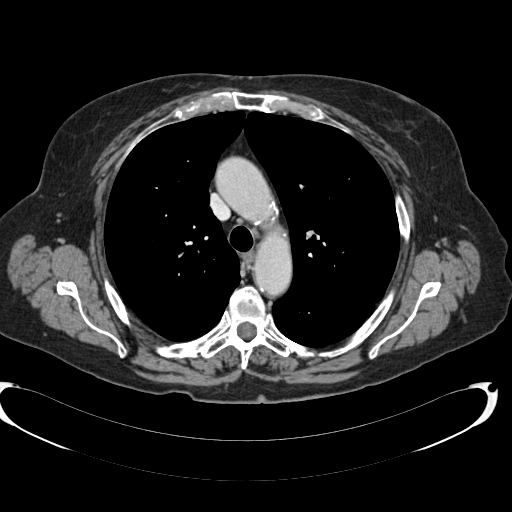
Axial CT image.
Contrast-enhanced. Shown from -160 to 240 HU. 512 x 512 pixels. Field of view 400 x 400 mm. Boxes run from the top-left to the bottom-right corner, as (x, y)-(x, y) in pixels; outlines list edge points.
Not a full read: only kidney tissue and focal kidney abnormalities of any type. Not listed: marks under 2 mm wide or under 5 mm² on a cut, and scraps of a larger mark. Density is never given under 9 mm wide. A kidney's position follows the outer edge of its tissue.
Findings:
This slice is about 21 cm above the level of the kidneys and shows no kidney.